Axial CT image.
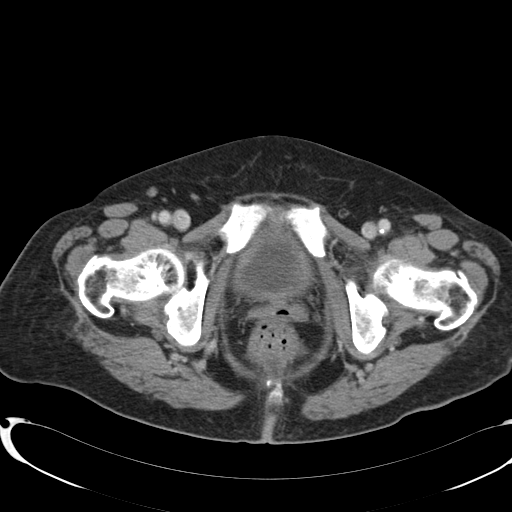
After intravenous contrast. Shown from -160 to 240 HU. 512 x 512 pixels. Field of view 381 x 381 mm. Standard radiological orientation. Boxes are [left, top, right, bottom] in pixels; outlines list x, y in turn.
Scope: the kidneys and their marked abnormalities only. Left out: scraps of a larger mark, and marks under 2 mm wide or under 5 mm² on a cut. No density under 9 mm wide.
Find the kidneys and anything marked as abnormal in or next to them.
No kidney is on this slice, which lies roughly 17 cm below the level of the kidneys.